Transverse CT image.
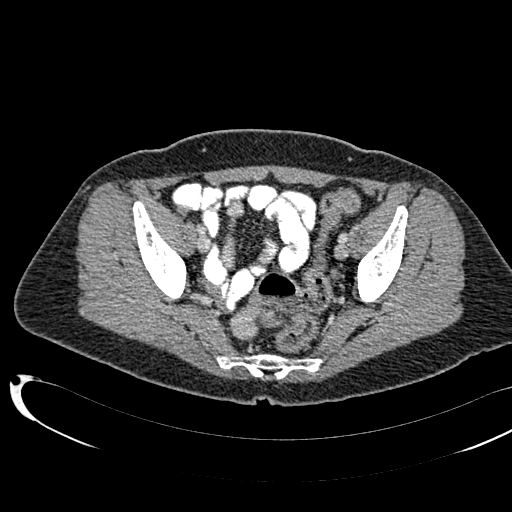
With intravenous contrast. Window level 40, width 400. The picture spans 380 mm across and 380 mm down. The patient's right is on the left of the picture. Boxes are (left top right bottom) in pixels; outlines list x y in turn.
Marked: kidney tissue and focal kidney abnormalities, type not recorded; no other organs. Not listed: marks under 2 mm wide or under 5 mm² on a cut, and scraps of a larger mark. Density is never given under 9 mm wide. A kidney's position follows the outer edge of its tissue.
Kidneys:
No kidney is on this slice, which lies about 12 cm below the level of the kidneys.